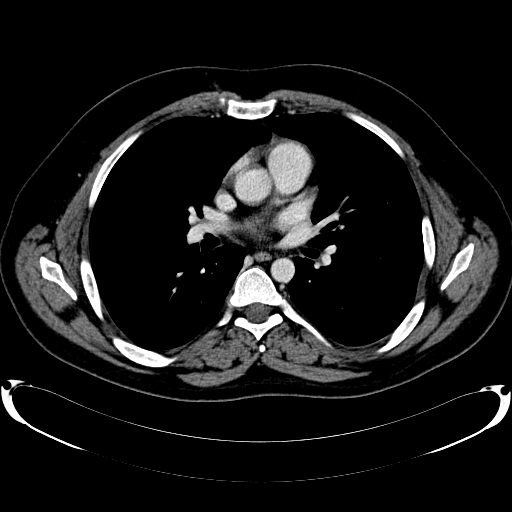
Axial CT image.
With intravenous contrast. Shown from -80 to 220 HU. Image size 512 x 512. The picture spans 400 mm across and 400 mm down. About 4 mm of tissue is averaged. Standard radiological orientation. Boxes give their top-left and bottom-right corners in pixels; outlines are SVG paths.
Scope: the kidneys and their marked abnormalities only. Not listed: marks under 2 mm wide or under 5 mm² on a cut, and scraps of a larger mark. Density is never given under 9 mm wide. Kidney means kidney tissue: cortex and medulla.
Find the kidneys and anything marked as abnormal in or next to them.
No kidney is on this slice, which lies about 16 cm above the level of the kidneys.